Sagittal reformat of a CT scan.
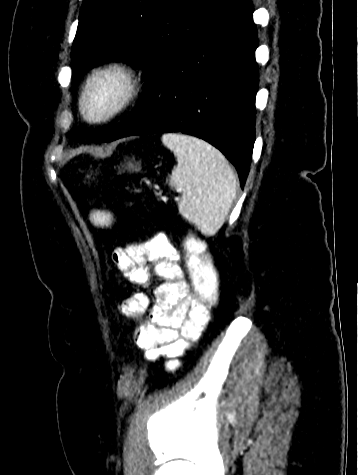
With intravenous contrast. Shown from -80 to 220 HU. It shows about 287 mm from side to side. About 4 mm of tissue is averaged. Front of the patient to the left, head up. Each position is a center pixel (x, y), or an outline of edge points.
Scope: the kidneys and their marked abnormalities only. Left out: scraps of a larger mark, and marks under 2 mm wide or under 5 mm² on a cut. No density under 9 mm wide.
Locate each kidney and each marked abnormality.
Left kidney tissue: outline (188, 238) (200, 239) (205, 243) (207, 247) (205, 252) (209, 255) (211, 263) (216, 273) (216, 277) (219, 281) (217, 286) (216, 303) (206, 302) (194, 289) (188, 272) (188, 265) (186, 263) (185, 241).
No abnormality is recorded in the left kidney on this cut.